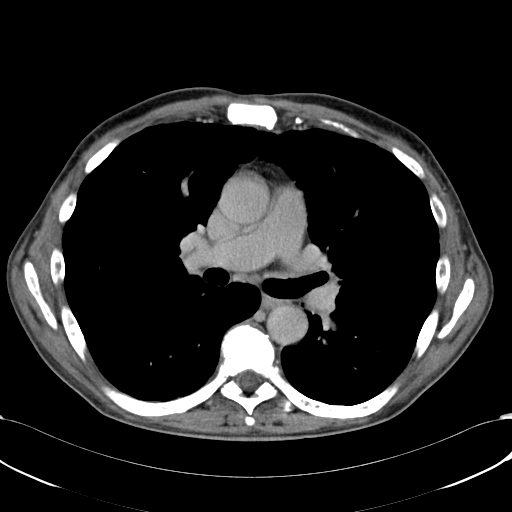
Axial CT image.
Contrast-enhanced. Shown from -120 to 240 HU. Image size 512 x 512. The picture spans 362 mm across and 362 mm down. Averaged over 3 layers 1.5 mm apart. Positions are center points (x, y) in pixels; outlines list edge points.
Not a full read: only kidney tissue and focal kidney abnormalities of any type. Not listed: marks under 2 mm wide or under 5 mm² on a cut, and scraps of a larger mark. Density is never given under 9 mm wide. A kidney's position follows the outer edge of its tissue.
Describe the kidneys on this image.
The slice lies above the level of the kidneys, by roughly 15 cm; no kidney tissue is cut.